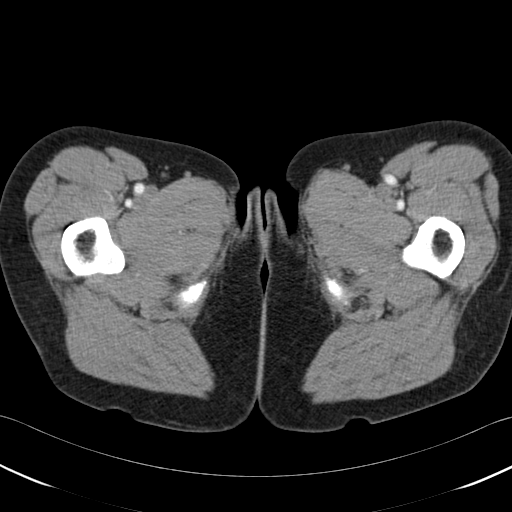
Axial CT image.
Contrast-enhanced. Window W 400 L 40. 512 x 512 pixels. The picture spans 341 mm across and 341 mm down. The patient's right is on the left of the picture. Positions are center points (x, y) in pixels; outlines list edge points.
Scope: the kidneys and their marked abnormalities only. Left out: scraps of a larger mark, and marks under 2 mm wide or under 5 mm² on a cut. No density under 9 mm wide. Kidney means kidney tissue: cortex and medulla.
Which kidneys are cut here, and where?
The slice lies below the level of the kidneys, by about 25 cm; no kidney tissue is cut.
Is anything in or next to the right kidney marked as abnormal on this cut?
No.
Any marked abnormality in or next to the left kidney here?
No.